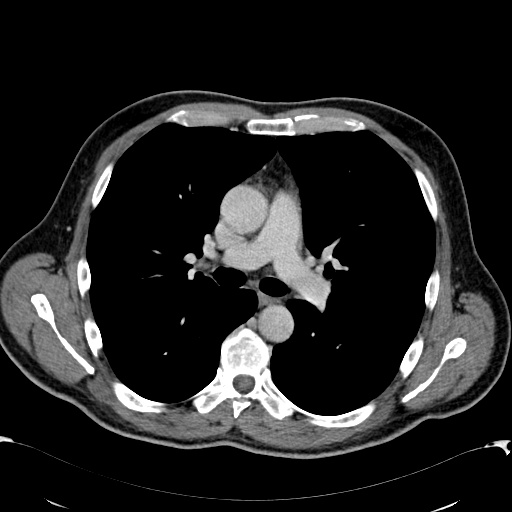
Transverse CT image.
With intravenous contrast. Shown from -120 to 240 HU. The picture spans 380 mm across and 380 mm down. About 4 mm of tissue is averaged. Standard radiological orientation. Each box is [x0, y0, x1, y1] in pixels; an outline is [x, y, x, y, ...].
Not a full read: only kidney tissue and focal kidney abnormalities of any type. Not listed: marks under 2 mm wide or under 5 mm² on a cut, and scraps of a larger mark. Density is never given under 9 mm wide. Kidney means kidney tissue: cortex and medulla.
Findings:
No kidney is on this slice, which lies about 14 cm above the level of the kidneys.